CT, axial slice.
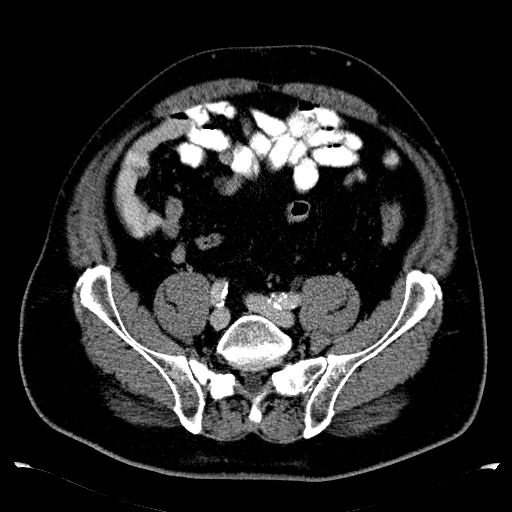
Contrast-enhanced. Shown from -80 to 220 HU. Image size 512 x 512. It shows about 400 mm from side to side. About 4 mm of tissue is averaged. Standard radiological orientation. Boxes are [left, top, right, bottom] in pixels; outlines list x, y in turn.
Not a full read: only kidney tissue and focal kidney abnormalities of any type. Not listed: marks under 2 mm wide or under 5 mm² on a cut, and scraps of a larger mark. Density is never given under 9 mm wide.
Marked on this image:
The slice lies below the level of the kidneys, by about 7 cm; no kidney tissue is cut.